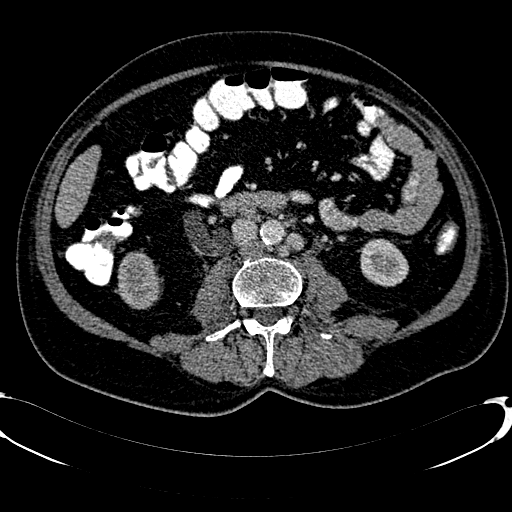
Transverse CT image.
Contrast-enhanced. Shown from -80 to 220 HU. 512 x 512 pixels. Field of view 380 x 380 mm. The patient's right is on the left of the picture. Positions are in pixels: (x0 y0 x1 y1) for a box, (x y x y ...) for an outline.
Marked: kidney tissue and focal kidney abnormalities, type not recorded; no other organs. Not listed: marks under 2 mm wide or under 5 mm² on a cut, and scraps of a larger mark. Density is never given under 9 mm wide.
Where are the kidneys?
Right kidney tissue: outline (133 253 144 254 152 261 155 265 156 273 160 281 160 291 157 299 151 306 146 308 138 308 129 304 123 299 119 291 118 273 121 262 125 257), at the level of its lower pole. Left kidney tissue: outline (375 238 384 238 385 240 391 241 399 248 399 250 403 253 408 261 408 266 410 267 410 271 408 272 406 280 399 286 377 286 376 284 369 282 362 275 360 264 361 249 369 240 374 240), at the level of its lower pole.
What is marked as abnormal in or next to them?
No abnormality is recorded in either kidney on this cut.